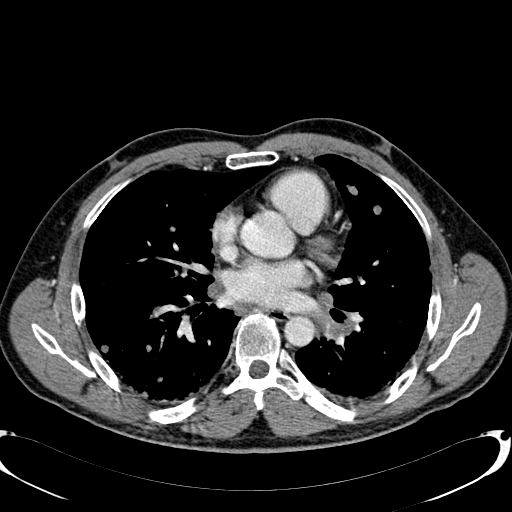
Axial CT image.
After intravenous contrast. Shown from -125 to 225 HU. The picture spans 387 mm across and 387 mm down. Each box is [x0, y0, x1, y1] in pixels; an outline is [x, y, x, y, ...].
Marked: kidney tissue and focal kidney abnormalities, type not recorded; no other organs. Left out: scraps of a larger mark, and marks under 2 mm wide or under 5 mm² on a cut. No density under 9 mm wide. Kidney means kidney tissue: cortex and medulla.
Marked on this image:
No kidney is on this slice, which lies about 12 cm above the level of the kidney.